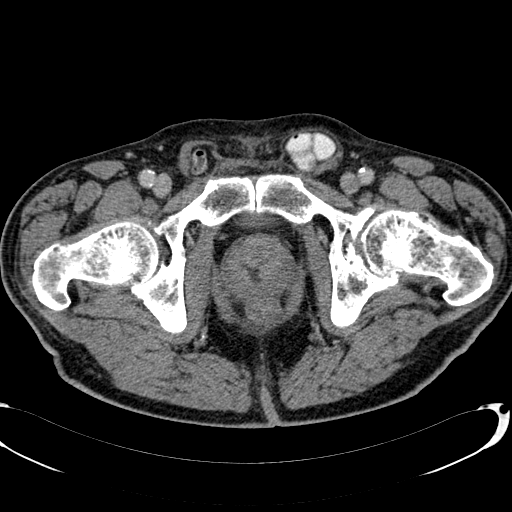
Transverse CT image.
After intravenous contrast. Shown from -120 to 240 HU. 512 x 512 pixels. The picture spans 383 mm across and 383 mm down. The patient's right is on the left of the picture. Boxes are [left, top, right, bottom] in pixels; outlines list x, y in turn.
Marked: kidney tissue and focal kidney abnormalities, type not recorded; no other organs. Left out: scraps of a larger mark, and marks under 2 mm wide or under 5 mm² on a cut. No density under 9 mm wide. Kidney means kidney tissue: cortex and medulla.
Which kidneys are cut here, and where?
This slice is about 12 cm below the level of the kidneys and shows no kidney.
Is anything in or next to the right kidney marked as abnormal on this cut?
No.
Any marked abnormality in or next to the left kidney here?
No.